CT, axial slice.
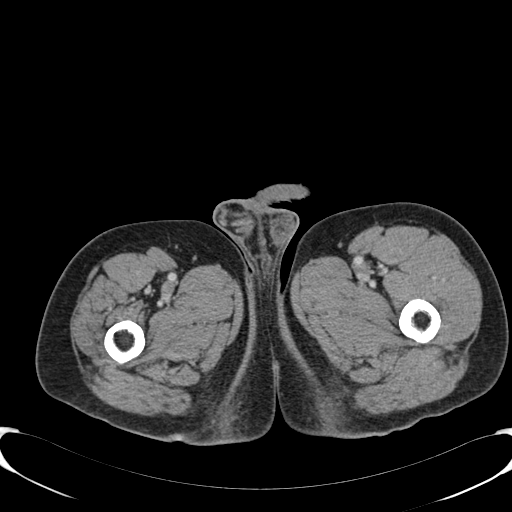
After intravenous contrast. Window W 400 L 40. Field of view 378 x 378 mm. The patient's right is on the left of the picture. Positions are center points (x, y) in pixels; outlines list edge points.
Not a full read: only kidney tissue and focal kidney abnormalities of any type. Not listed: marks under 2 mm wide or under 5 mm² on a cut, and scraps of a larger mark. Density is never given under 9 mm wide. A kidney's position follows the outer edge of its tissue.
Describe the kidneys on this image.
This slice is roughly 24 cm below the level of the kidney and shows no kidney.